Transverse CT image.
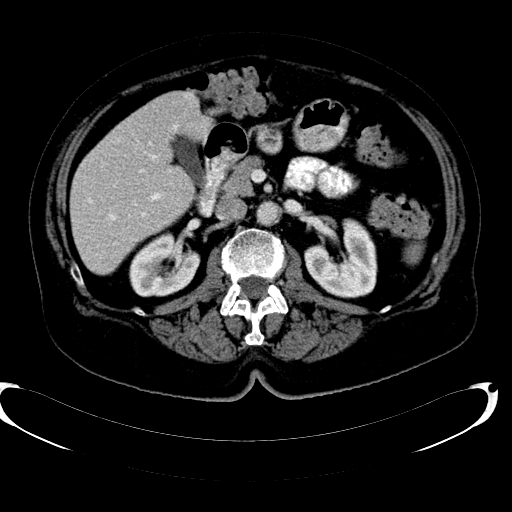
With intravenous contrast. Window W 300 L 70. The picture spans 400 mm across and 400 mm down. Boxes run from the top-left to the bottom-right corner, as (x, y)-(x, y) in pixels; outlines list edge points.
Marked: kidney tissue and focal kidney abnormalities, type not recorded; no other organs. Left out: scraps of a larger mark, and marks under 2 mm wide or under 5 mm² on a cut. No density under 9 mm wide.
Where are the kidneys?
Right kidney (127, 231)-(202, 299). Left kidney tissue: (303, 217)-(380, 299).
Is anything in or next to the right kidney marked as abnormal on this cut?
No. No focal lesion is recorded in the right kidney on this cut.
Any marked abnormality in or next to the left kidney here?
None to list on this cut.